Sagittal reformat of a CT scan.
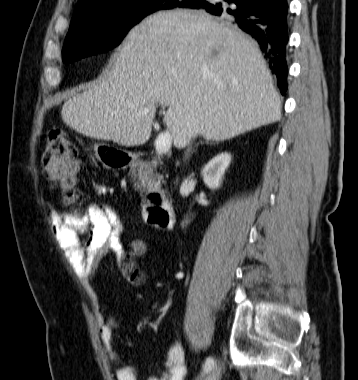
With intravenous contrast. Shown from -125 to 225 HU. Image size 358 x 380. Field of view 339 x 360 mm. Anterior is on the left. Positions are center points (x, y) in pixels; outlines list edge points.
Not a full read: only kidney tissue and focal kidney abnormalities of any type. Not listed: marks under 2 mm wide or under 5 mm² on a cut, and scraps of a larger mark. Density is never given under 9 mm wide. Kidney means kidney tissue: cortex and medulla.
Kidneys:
Right kidney tissue: outline (225, 152) (230, 155) (229, 166) (225, 172) (221, 184) (217, 188) (211, 189) (206, 185) (204, 181) (203, 176) (204, 167) (215, 155) (218, 155).
No lesion is recorded in the right kidney on this cut.